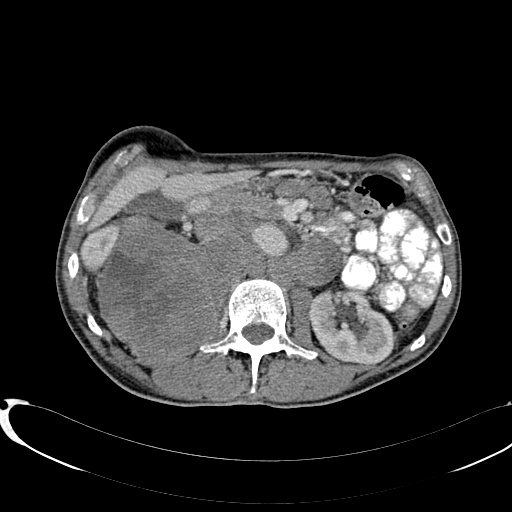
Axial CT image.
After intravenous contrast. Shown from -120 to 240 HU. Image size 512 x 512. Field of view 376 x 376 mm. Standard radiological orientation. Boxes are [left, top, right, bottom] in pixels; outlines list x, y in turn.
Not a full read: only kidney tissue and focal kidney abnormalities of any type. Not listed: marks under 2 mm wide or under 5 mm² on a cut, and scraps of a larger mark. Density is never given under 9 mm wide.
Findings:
Right kidney [80, 221, 120, 274]. The left renal parenchyma is at [308, 293, 396, 367], at the level of its interpolar region.
No focal abnormality is marked in either kidney on this image.